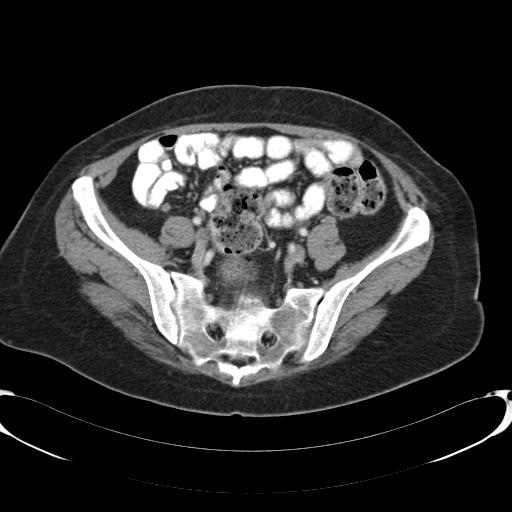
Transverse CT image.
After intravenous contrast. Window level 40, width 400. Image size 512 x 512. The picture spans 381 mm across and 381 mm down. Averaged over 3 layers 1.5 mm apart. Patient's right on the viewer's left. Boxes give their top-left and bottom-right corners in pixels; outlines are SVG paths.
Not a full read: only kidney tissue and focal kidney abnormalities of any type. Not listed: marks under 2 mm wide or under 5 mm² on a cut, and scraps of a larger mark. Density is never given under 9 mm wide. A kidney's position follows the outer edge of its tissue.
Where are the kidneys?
No kidney is on this slice, which lies about 8 cm below the level of the kidneys.
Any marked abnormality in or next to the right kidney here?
No.
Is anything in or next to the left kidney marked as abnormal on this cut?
No.